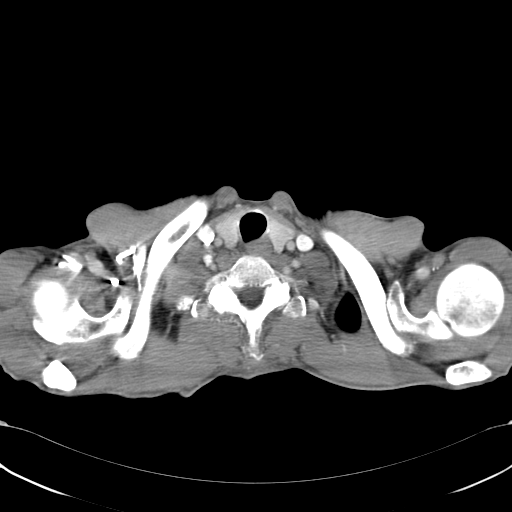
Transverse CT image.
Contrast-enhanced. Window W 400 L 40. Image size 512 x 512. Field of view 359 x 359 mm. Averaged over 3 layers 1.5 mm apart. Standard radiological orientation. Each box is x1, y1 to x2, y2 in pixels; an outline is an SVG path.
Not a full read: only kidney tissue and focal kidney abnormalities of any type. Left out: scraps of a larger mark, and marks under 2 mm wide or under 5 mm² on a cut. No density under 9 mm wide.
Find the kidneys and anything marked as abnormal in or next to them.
This slice is roughly 32 cm above the level of the kidney and shows no kidney.